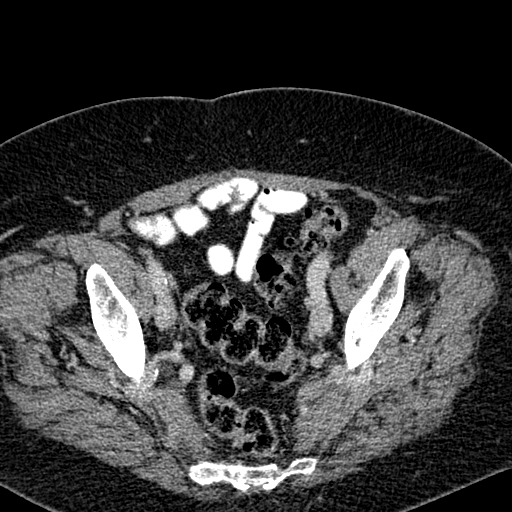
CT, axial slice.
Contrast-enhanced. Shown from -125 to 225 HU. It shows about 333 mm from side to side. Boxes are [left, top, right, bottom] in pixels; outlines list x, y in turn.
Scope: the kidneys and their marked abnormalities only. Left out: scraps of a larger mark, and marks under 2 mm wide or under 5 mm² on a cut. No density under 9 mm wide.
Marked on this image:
The slice lies below the level of the kidneys, by roughly 11 cm; no kidney tissue is cut.